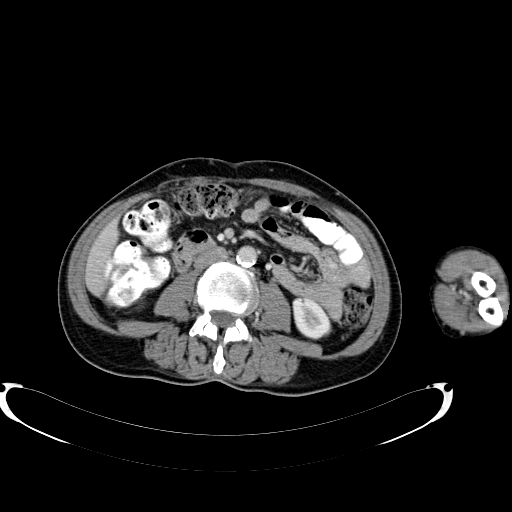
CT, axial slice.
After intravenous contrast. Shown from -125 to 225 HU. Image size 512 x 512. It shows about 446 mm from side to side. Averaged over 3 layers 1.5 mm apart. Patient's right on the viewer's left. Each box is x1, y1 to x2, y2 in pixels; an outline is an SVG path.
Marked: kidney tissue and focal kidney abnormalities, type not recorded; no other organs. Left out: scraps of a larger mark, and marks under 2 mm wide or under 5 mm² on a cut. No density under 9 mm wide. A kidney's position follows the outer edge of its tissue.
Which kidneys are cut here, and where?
This cut lies at the very end of the right kidney. The left renal parenchyma is at x1=291 y1=296 x2=332 y2=342; the slice crosses its lower pole.
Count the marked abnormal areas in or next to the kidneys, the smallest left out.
One.
- Left renal focal abnormality, at x1=300 y1=298 x2=305 y2=304; smaller than 5 mm in this plane.